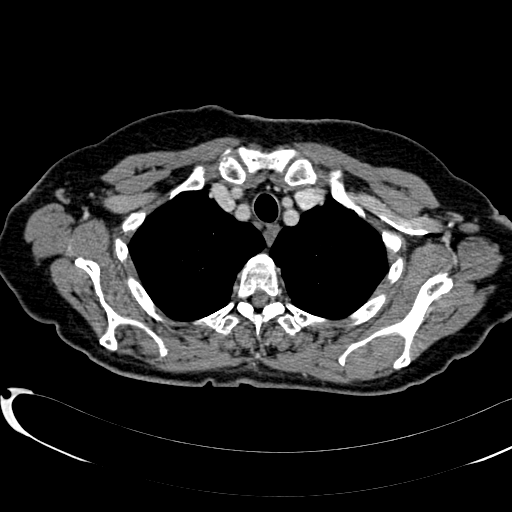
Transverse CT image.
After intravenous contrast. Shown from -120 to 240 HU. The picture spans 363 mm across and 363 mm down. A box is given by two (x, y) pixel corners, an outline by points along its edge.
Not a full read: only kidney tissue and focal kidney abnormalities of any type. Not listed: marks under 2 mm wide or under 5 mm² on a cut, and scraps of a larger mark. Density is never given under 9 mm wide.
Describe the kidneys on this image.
This slice is about 22 cm above the level of the kidneys and shows no kidney.